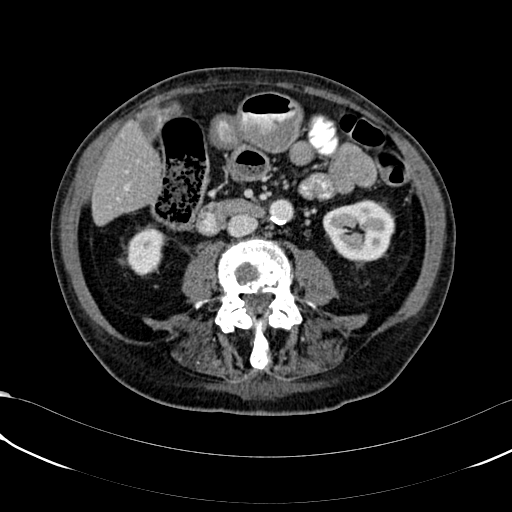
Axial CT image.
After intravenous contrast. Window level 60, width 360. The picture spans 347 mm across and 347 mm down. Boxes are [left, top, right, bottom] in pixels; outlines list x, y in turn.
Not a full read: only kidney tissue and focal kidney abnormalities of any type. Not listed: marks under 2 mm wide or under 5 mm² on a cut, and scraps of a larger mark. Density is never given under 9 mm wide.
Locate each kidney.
Right kidney tissue: [126, 227, 167, 276], at the level of its lower pole. Left kidney [321, 199, 396, 263].
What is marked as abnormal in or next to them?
No focal abnormality is marked in either kidney on this image.